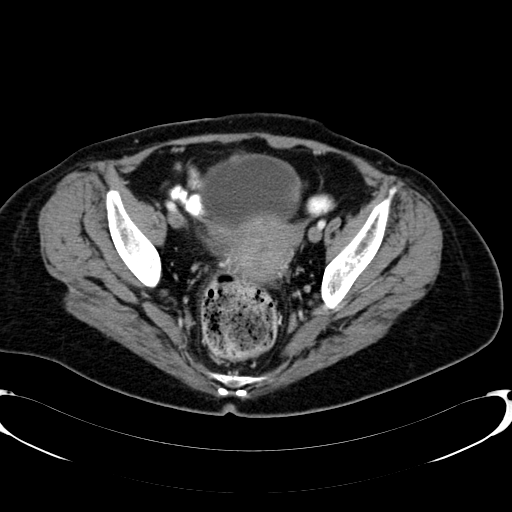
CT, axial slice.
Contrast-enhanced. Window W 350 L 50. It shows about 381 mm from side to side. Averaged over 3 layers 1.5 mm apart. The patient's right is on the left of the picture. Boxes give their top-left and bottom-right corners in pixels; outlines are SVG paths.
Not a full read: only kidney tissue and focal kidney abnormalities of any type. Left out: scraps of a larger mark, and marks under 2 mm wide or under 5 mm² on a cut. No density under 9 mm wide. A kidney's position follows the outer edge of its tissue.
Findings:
The slice lies below the level of the kidneys, by roughly 12 cm; no kidney tissue is cut.